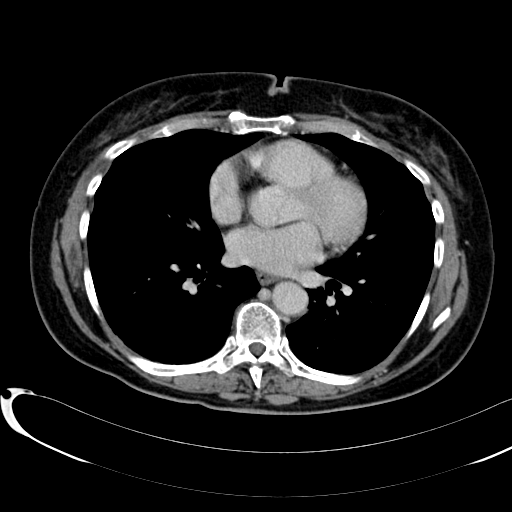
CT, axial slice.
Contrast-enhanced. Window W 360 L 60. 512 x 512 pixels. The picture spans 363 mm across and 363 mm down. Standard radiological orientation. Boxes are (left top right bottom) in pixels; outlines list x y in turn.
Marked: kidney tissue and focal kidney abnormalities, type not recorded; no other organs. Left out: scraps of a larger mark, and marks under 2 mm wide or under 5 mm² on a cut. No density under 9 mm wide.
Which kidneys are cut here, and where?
The slice lies above the level of the kidneys, by roughly 11 cm; no kidney tissue is cut.
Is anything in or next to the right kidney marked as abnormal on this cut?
No.
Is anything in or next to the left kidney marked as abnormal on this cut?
No.